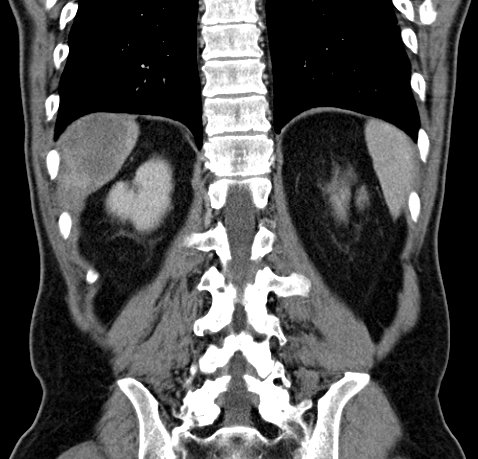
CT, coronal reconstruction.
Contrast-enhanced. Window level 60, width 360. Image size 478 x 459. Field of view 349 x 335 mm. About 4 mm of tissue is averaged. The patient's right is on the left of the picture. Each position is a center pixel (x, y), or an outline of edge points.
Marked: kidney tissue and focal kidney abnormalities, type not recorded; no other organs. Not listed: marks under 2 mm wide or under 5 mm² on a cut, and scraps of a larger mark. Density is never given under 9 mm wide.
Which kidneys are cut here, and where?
Right kidney tissue: outline (148, 162) (160, 162) (167, 165) (171, 175) (171, 192) (169, 200) (169, 209) (162, 216) (158, 224) (154, 228) (142, 229) (138, 228) (130, 220) (123, 219) (119, 217) (116, 213) (112, 212) (108, 207) (108, 197) (111, 191) (119, 182) (126, 182) (126, 184) (129, 186) (129, 190) (137, 191) (139, 188) (134, 185) (133, 181) (138, 170). Left kidney tissue: outline (343, 189) (348, 190) (349, 192) (347, 209) (344, 212) (337, 212) (335, 211) (333, 207) (332, 198) (337, 192).
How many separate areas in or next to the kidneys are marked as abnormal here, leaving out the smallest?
One.
- Right renal focal lesion, at center (132, 186); seen only at its margin on this cut.
No focal lesion is recorded in the left kidney on this cut.